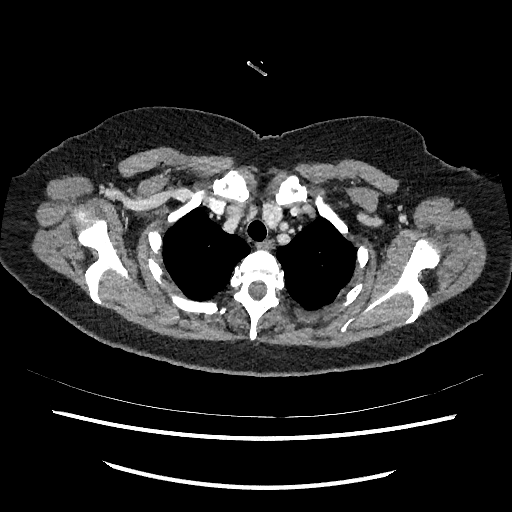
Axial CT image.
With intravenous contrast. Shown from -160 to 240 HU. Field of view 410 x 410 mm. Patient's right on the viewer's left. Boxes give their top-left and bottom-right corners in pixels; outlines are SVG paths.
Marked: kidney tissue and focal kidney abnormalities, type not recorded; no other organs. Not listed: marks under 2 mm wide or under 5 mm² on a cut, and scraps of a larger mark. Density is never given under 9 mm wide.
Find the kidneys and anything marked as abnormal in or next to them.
The slice lies above the level of the kidneys, by about 22 cm; no kidney tissue is cut.